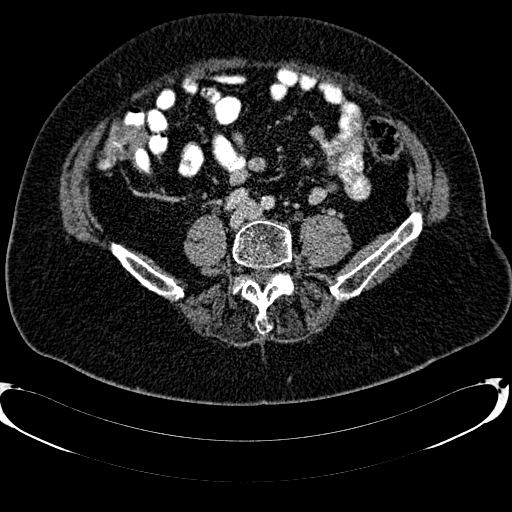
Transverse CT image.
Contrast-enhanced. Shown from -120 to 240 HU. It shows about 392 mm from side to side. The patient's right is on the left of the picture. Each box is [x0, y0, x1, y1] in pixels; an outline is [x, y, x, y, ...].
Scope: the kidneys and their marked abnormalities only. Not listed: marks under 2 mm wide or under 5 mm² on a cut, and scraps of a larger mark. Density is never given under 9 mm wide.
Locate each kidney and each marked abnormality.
No kidney is on this slice, which lies about 3 cm below the level of the kidneys.